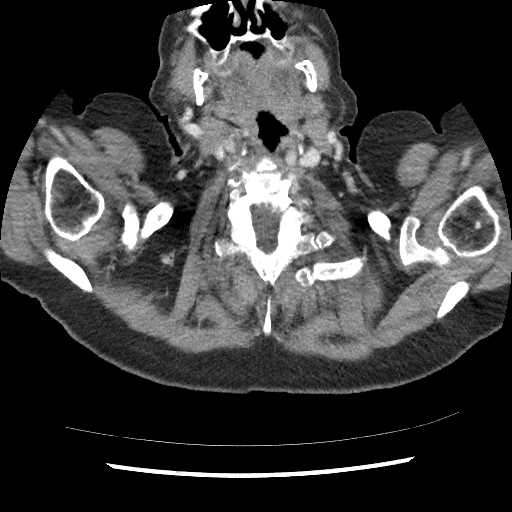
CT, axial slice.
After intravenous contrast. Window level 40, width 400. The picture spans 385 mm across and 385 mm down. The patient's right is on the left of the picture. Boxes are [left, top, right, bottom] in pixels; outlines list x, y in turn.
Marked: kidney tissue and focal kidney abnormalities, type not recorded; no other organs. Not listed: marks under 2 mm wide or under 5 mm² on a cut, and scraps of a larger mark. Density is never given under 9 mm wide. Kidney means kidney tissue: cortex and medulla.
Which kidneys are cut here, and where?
No kidney is on this slice, which lies roughly 21 cm above the level of the kidneys.
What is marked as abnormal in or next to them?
None.